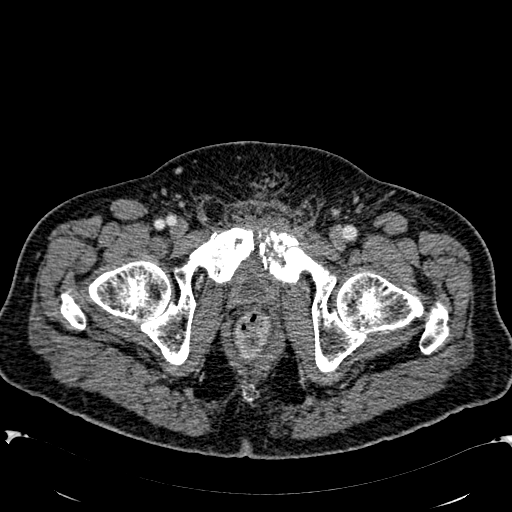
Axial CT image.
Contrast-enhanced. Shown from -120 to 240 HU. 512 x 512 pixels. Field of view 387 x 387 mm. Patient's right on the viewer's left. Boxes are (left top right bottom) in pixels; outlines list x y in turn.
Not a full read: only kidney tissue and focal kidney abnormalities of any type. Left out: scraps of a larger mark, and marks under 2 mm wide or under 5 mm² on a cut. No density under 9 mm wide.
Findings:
This slice is roughly 19 cm below the level of the kidneys and shows no kidney.